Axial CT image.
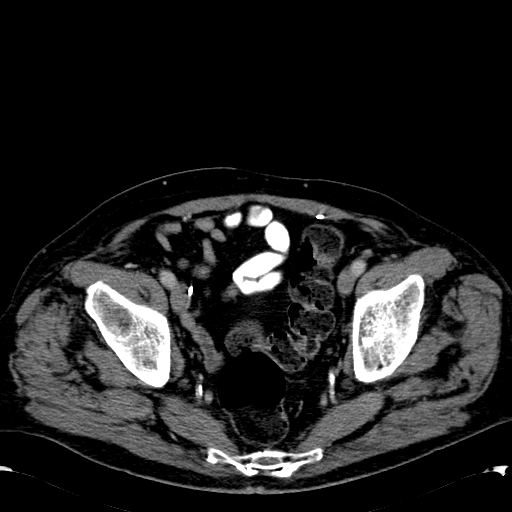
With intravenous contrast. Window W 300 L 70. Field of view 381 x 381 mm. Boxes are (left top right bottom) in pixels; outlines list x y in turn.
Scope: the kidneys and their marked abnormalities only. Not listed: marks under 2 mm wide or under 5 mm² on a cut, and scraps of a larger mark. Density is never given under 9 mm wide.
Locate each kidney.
This slice is roughly 14 cm below the level of the kidneys and shows no kidney.
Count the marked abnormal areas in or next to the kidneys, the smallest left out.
None.